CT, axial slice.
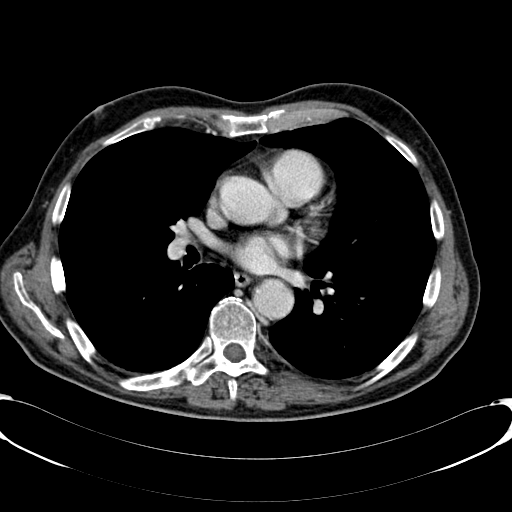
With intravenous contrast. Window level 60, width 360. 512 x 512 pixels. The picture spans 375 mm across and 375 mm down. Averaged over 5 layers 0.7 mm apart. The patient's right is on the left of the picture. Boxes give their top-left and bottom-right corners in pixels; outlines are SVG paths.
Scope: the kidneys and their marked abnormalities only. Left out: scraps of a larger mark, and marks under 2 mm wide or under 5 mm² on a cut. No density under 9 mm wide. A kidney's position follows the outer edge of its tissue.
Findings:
The slice lies above the level of the kidneys, by about 13 cm; no kidney tissue is cut.